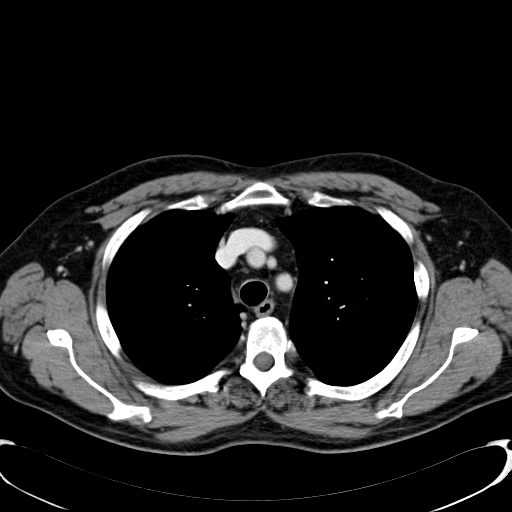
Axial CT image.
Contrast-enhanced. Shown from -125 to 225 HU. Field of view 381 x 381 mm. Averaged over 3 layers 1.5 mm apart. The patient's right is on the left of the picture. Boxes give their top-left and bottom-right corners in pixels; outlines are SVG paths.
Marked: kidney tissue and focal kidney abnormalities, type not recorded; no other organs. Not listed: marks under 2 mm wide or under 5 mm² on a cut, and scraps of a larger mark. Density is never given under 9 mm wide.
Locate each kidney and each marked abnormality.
The slice lies above the level of the kidneys, by roughly 23 cm; no kidney tissue is cut.